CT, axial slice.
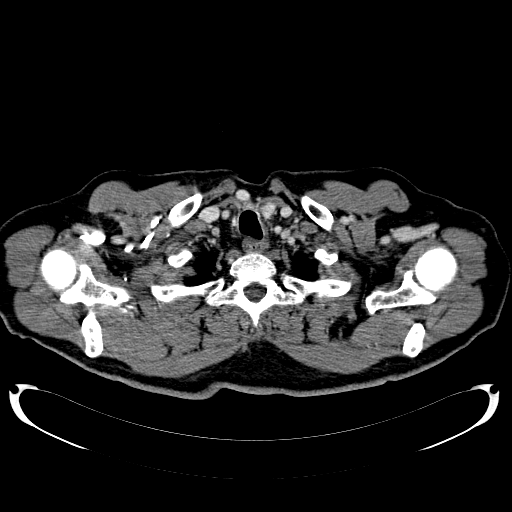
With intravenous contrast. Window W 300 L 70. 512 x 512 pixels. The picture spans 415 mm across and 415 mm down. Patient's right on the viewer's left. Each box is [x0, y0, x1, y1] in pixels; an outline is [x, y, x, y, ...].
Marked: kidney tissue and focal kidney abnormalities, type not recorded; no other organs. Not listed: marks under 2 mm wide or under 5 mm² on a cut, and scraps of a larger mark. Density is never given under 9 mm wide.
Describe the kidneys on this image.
No kidney is on this slice, which lies roughly 24 cm above the level of the kidneys.